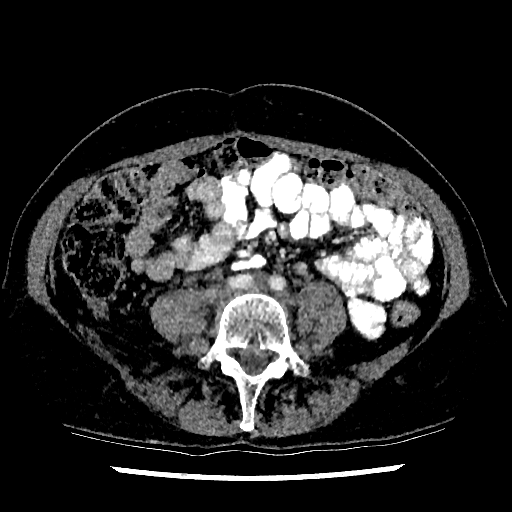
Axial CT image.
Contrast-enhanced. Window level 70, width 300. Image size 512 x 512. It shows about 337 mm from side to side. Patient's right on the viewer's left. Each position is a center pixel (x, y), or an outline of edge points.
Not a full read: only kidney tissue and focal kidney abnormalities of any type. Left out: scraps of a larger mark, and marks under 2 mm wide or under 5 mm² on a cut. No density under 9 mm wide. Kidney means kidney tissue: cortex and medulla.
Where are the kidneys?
No kidney is on this slice, which lies less than 3 cm below the level of the kidneys.
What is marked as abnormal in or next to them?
None.